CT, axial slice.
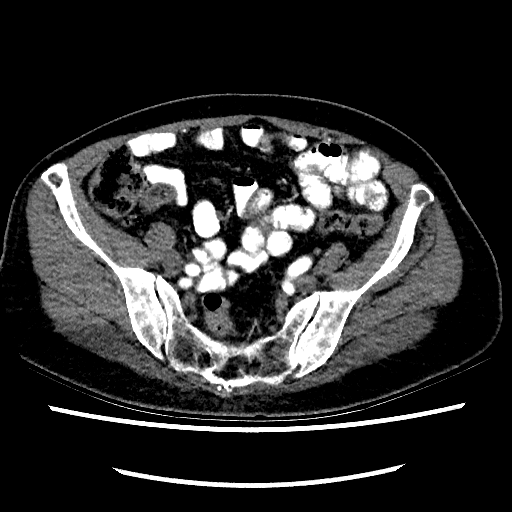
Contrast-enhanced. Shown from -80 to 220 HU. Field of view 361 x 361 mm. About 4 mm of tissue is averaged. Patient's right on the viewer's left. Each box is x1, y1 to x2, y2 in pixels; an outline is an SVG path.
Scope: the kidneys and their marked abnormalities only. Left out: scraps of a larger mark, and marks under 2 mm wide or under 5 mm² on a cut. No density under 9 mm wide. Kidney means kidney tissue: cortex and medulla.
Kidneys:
The slice lies below the level of the kidneys, by about 6 cm; no kidney tissue is cut.